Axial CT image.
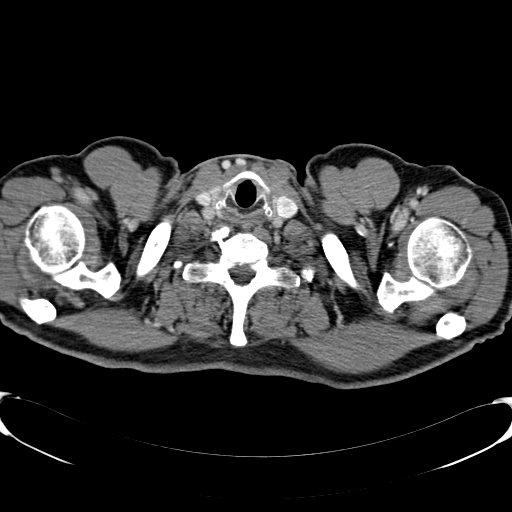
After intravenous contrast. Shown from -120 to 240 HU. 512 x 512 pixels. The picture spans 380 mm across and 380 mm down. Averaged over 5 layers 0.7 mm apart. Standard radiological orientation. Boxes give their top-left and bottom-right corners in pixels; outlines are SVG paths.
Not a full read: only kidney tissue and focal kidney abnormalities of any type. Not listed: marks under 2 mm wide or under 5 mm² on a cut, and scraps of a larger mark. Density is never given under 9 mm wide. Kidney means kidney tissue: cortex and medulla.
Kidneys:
The slice lies above the level of the kidneys, by about 29 cm; no kidney tissue is cut.